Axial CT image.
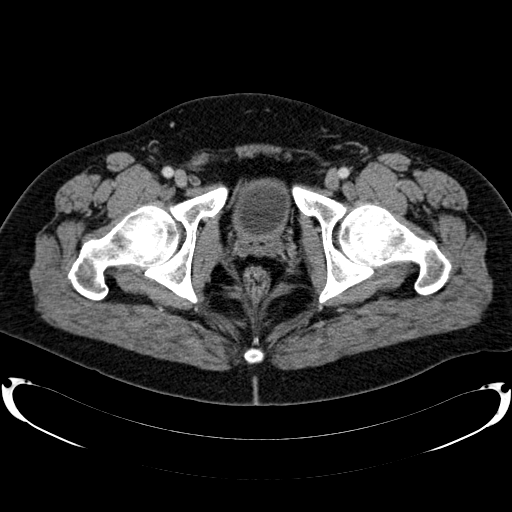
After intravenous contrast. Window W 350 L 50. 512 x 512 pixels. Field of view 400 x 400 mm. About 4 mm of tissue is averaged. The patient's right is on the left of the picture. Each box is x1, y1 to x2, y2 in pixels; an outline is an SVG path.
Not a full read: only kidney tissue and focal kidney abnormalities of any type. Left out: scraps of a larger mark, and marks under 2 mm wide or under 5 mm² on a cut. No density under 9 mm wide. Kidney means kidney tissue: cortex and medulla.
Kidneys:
This slice is about 20 cm below the level of the kidneys and shows no kidney.